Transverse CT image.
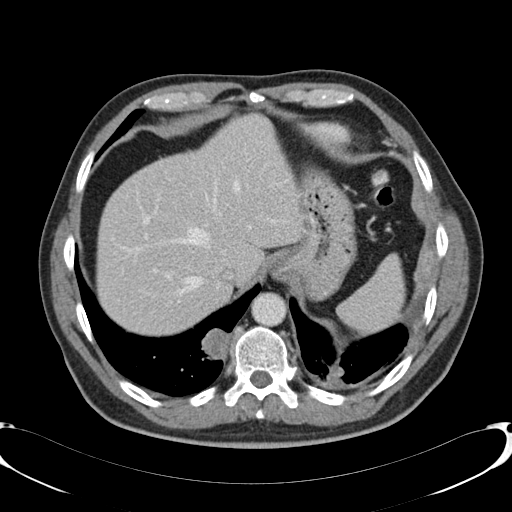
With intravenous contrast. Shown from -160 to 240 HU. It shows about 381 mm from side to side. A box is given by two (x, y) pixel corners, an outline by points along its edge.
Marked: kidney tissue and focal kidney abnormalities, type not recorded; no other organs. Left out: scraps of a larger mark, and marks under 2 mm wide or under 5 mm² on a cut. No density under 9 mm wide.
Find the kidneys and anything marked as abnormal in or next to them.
This slice is roughly 6 cm above the level of the kidneys and shows no kidney.